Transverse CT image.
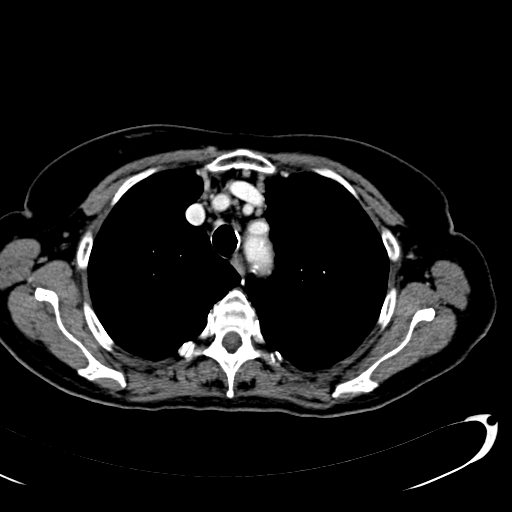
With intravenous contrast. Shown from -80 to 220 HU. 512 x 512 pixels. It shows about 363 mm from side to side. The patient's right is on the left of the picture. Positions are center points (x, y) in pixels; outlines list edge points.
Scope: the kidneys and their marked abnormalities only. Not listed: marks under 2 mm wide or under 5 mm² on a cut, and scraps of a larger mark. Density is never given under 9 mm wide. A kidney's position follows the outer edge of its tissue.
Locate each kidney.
No kidney is on this slice, which lies about 21 cm above the level of the kidneys.
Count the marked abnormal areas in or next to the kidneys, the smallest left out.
None.